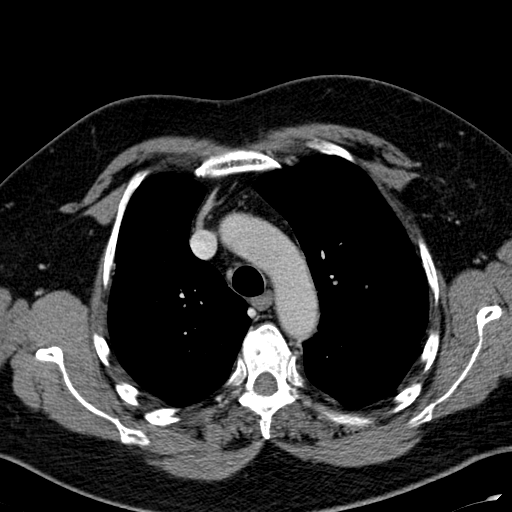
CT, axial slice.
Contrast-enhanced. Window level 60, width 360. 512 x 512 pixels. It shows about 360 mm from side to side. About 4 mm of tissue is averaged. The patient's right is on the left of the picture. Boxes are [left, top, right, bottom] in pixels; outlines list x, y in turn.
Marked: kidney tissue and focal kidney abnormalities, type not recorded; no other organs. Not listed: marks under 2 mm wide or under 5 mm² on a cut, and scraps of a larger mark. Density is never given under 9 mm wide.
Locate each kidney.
No kidney is on this slice, which lies roughly 20 cm above the level of the kidneys.
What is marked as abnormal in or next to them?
None.